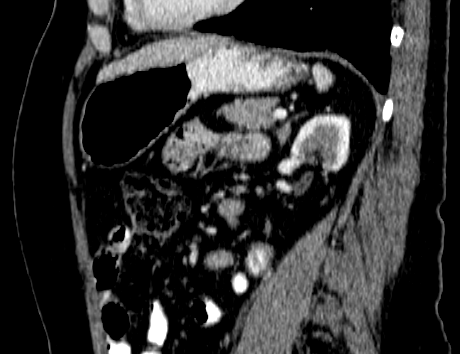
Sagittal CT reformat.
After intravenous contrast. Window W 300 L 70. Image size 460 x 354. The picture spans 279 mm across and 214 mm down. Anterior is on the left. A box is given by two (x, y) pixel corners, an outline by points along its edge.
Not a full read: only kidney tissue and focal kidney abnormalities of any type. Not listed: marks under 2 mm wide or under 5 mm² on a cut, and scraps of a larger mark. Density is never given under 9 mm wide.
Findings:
The left renal parenchyma is at (289, 109)-(352, 173).
No focal abnormality is marked in the left kidney on this image.